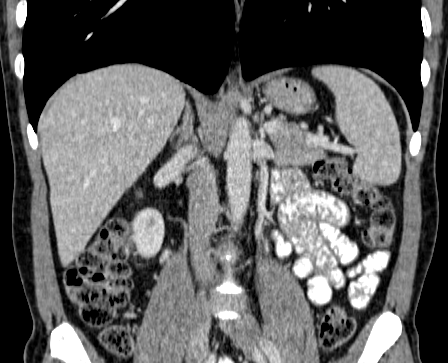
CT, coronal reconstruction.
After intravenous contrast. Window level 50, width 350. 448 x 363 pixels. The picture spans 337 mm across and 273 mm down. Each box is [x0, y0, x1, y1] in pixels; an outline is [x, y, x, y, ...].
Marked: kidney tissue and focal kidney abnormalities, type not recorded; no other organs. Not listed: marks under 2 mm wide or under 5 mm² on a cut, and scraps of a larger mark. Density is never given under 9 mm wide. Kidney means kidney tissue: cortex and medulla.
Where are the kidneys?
Right kidney [130, 205, 167, 261]. The left kidney is not seen on this cut.
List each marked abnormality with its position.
No focal lesion is recorded in the right kidney on this cut.